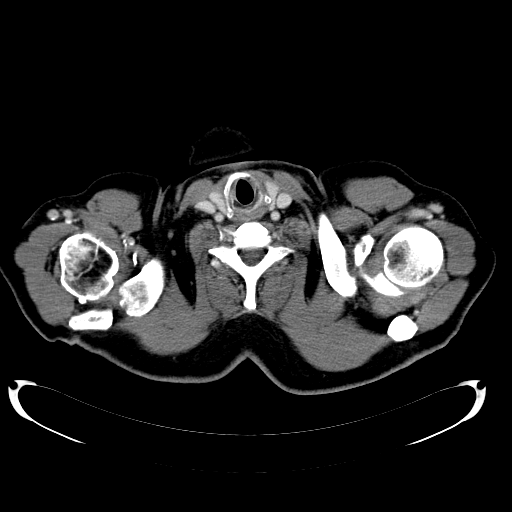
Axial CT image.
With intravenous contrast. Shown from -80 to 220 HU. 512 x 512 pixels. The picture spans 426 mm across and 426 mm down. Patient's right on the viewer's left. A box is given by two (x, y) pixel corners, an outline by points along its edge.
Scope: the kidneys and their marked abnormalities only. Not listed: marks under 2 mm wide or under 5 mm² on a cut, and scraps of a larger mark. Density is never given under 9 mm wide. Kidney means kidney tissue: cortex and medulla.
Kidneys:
This slice is roughly 29 cm above the level of the kidneys and shows no kidney.